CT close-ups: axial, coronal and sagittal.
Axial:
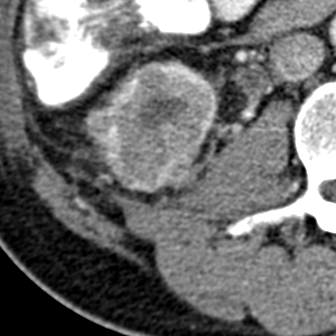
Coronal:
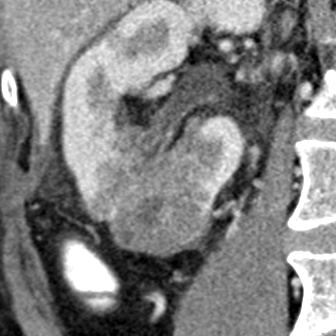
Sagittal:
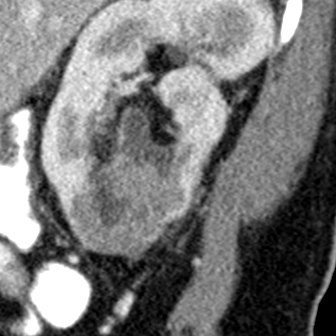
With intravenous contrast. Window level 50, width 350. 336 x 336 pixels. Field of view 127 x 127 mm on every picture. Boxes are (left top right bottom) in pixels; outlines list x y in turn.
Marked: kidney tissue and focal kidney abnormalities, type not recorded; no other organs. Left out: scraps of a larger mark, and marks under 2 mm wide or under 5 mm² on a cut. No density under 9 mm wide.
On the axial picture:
Right kidney tissue: in two parts, (104 66 146 116) and outline (158 63 186 64 191 68 196 76 212 83 215 88 215 93 217 95 217 110 215 119 213 118 209 124 206 131 206 136 203 138 201 136 201 127 203 124 203 120 210 115 210 108 212 101 209 98 210 95 208 91 204 88 198 87 195 83 188 81 175 74 169 73 167 71 159 69 149 69 151 64), at the level of its lower pole.
The right kidney has a focal lesion of 4.7 x 4.5 cm, posterior part, outline (144 69 162 69 196 83 199 87 205 88 209 91 210 97 212 98 212 106 210 116 207 117 203 122 201 133 202 140 199 145 197 155 178 172 170 176 166 181 161 182 160 182 162 183 159 187 137 191 123 181 114 167 117 156 115 150 118 148 118 136 113 131 111 131 106 135 94 136 92 134 88 118 91 118 97 113 108 113 114 111 119 107 119 105 126 102 136 89 138 79); attenuation near 60 HU, darker than the nearby kidney tissue (about 115 HU).
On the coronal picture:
Right kidney tissue: in two parts, outline (152 0 167 0 176 3 185 3 191 0 263 0 263 13 259 24 248 31 229 30 217 27 206 19 202 20 199 25 191 30 188 34 188 47 185 59 153 74 140 86 127 93 118 95 113 99 111 104 113 109 111 124 120 135 126 132 127 151 129 153 150 153 157 157 162 157 176 153 179 157 171 160 159 170 150 173 135 173 126 166 108 166 102 168 100 171 101 179 109 183 109 189 99 191 97 193 98 197 93 201 93 205 89 206 76 174 65 156 62 133 62 113 65 91 78 59 104 38 119 22 138 7) and outline (213 115 227 117 239 127 242 141 241 158 239 165 232 172 214 203 206 211 201 209 201 206 206 203 209 194 205 185 213 183 216 180 216 172 221 165 220 162 223 155 222 144 201 134 202 127 200 122).
Focal lesion of the right kidney, 5.6 x 4.3 cm, outline (192 119 196 119 202 126 203 128 201 133 203 135 221 142 224 147 221 167 216 173 217 179 214 183 205 187 209 191 209 195 206 204 201 207 210 214 203 234 194 240 191 248 181 250 170 256 149 255 122 248 119 242 114 238 109 228 108 221 104 218 96 218 90 212 93 200 97 197 97 191 106 190 109 187 109 184 101 180 100 169 106 166 120 165 127 166 132 171 138 173 148 173 159 169 170 160 178 157 173 150 177 146 177 143 184 132 184 127).
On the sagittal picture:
Right kidney tissue: outline (119 0 265 0 273 10 275 35 265 57 260 62 245 73 221 86 221 99 228 111 226 127 216 143 208 161 194 180 193 200 189 204 184 197 182 187 177 177 181 166 186 162 183 159 175 159 165 166 152 166 133 161 128 168 124 170 117 170 110 177 104 174 92 174 88 178 88 192 73 199 70 202 70 210 68 213 65 213 53 183 46 175 41 165 40 138 44 129 46 117 53 106 56 96 64 81 64 75 72 62 89 23 108 6).
Focal lesion of the right kidney, 5.0 x 3.6 cm, outline (176 158 181 158 186 161 177 176 187 200 187 207 179 217 171 220 167 224 166 227 161 231 160 236 142 255 141 258 133 259 123 255 100 254 90 248 84 247 81 244 67 216 70 209 70 201 77 195 85 194 87 192 88 177 90 174 105 174 109 177 117 169 125 169 132 161 154 166 164 166).
Axial (86 67 214 193), coronal (88 117 226 258) and sagittal (65 156 189 261) show the same focal lesion: right kidney, reaching from the interpolar region down to the lower pole, transverse 51 mm, AP 46 mm, craniocaudal 52 mm.